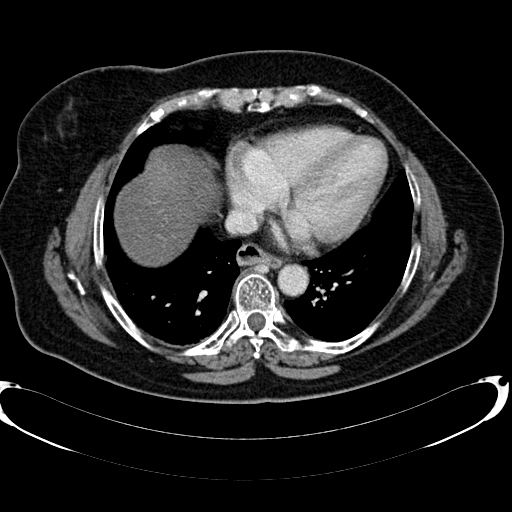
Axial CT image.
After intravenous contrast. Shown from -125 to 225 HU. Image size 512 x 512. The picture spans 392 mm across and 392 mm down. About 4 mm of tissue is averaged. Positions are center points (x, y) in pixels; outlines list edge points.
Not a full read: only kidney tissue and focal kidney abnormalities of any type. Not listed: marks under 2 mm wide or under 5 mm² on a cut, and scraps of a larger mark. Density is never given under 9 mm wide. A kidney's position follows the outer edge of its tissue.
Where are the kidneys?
No kidney is on this slice, which lies roughly 8 cm above the level of the kidneys.
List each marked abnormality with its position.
None.